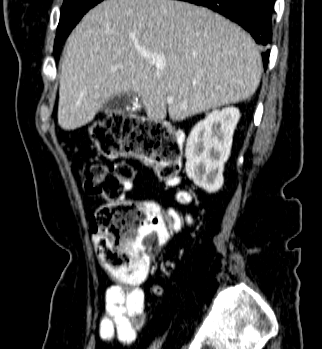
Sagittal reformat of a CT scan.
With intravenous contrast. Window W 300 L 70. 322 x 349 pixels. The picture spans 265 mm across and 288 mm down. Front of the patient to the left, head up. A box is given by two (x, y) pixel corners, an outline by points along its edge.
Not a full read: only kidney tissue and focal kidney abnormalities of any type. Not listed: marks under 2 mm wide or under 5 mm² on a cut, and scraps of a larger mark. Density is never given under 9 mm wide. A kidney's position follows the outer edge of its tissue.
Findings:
Right kidney tissue: (184, 105)-(241, 195).
The right kidney shows no marked abnormality here.